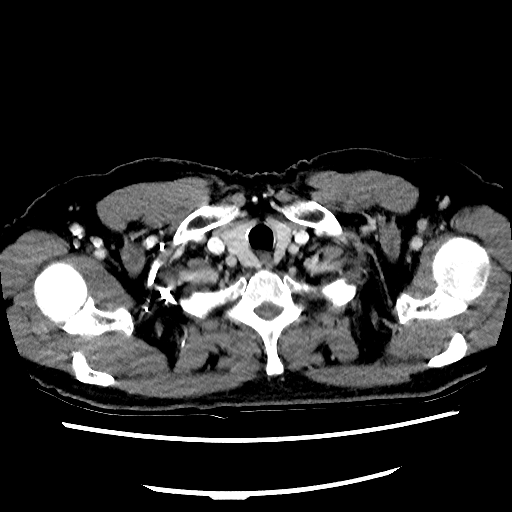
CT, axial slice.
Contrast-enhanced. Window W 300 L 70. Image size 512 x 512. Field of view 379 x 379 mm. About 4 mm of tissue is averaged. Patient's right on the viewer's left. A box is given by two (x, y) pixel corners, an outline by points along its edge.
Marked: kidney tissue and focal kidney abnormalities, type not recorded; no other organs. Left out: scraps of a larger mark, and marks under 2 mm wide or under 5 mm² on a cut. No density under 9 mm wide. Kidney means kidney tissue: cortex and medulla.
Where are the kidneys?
The slice lies above the level of the kidneys, by about 28 cm; no kidney tissue is cut.
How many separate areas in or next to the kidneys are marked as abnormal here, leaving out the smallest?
None.